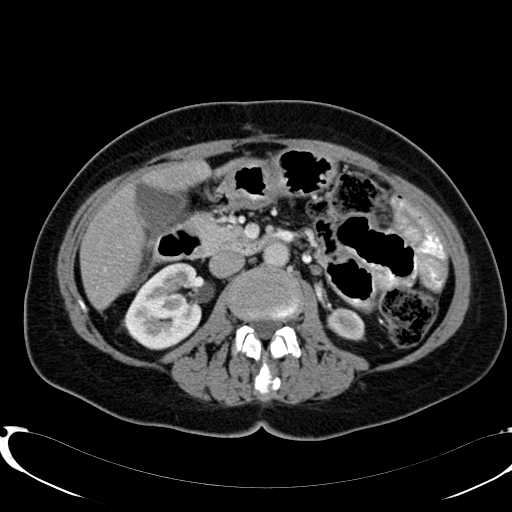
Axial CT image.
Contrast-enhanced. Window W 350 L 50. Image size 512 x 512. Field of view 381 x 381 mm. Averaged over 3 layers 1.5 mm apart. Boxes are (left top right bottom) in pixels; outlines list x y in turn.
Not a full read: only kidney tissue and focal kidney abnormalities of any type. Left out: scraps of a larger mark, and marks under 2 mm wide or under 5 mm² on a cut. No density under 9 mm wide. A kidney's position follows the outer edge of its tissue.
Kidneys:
Right kidney tissue: outline (176 263 184 263 185 265 194 267 196 275 195 281 191 285 184 286 183 288 178 289 175 292 183 296 188 304 198 305 200 311 202 312 202 316 200 317 198 327 187 337 181 340 179 343 172 345 171 347 152 349 146 347 145 345 142 345 139 341 137 341 130 335 128 329 125 327 126 313 128 312 130 305 132 304 134 298 136 297 142 286 165 267 175 265), at the level of its interpolar region. Left kidney tissue: outline (339 309 352 310 363 320 364 323 363 339 360 340 345 339 344 337 337 335 334 331 332 331 328 327 329 314 332 312 335 312 336 310); the slice crosses its lower pole.
No focal abnormality is marked in either kidney on this image.